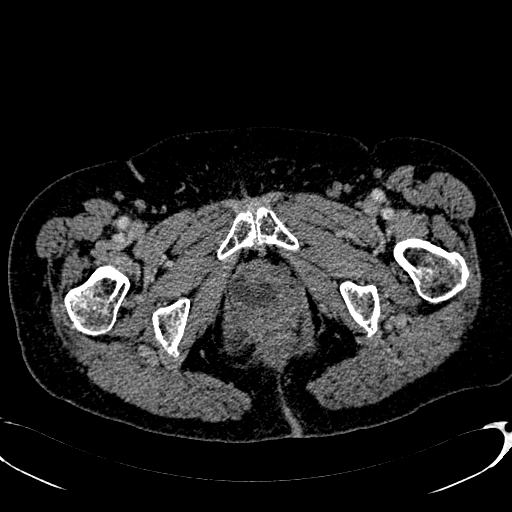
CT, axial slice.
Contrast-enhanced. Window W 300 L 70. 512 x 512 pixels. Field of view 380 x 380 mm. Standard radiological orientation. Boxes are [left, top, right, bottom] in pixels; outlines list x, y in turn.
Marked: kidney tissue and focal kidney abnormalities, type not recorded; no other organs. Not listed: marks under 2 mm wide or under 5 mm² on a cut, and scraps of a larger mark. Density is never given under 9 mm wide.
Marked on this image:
This slice is roughly 16 cm below the level of the kidneys and shows no kidney.